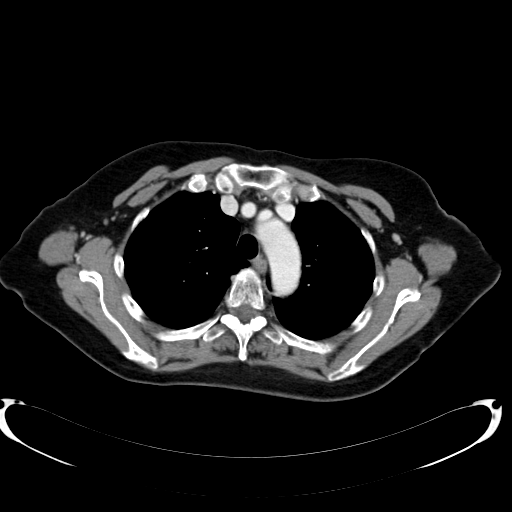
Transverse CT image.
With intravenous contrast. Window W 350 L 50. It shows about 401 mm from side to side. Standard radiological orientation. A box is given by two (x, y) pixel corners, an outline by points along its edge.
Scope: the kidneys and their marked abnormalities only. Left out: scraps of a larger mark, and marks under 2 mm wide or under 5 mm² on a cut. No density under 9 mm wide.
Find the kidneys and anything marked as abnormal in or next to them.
No kidney is on this slice, which lies about 18 cm above the level of the kidneys.